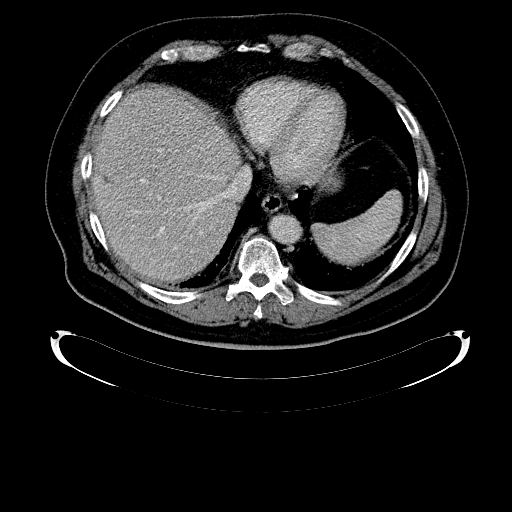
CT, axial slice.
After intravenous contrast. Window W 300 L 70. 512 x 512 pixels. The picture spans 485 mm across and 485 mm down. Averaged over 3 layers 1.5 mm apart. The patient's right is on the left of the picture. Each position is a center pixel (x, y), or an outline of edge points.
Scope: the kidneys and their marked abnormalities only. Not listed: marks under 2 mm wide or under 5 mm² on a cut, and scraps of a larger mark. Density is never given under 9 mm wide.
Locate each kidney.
The slice lies above the level of the kidneys, by roughly 6 cm; no kidney tissue is cut.
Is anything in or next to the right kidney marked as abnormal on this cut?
No.
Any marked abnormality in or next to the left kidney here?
No.